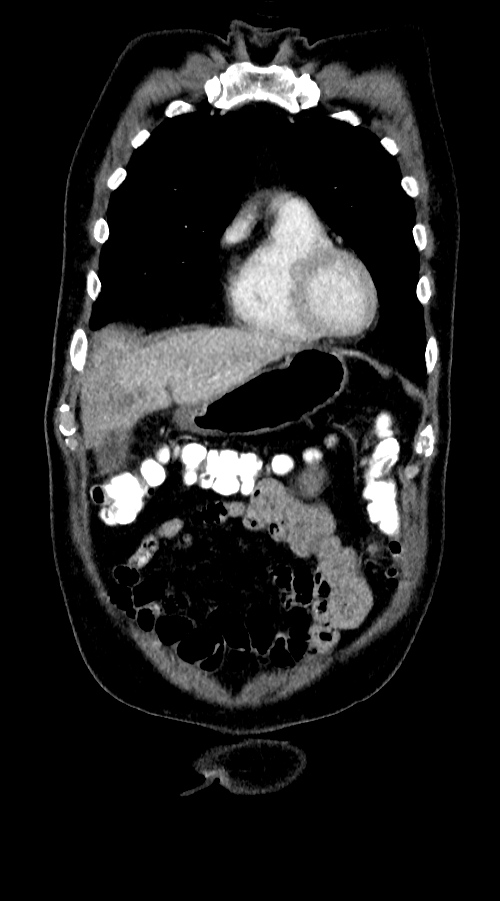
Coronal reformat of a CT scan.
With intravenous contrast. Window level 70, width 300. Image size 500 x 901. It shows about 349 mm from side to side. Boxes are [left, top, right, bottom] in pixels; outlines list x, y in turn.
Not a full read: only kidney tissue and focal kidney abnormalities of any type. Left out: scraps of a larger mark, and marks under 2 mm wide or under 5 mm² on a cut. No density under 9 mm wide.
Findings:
The right kidney is not seen on this cut. On the left, this cut meets only the abnormality; it joins the kidney tissue on other slices.
The left kidney has an abnormality of 24 x 18 mm, at [297, 467, 329, 499]; average density 50 HU.